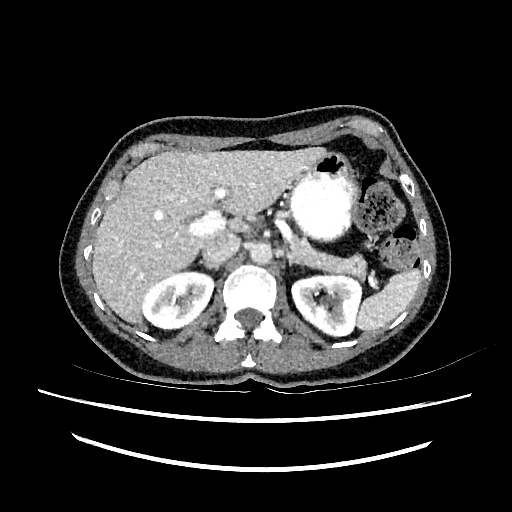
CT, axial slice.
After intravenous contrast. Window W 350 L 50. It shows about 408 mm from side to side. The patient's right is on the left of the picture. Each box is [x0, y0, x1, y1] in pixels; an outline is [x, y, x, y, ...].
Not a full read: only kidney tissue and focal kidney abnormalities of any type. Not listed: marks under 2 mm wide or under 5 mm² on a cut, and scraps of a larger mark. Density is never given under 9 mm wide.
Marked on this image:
Right kidney tissue: outline [183, 272, 203, 273, 209, 275, 212, 278, 214, 281, 214, 289, 208, 305, 198, 318, 191, 323, 183, 327, 180, 327, 180, 329, 165, 330, 154, 326, 149, 322, 144, 315, 143, 301, 146, 295, 160, 281, 175, 274]; the slice crosses its upper third. Left kidney tissue: outline [315, 276, 348, 276, 356, 281, 361, 287, 359, 306, 354, 318, 354, 328, 347, 336, 329, 336, 324, 331, 312, 325, 305, 317, 303, 318, 301, 312, 299, 312, 299, 310, 296, 308, 293, 302, 291, 288, 297, 282].
No focal lesion is recorded in either kidney on this cut.